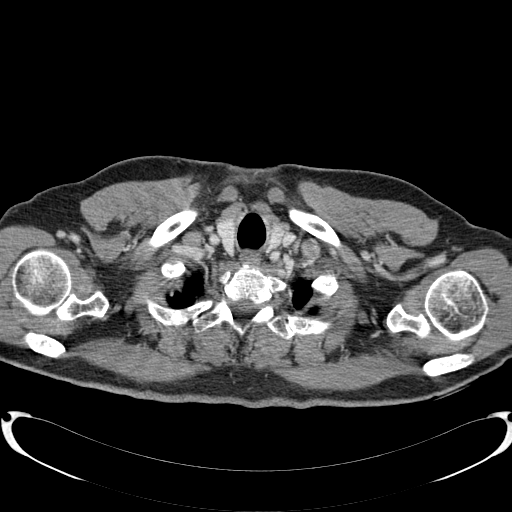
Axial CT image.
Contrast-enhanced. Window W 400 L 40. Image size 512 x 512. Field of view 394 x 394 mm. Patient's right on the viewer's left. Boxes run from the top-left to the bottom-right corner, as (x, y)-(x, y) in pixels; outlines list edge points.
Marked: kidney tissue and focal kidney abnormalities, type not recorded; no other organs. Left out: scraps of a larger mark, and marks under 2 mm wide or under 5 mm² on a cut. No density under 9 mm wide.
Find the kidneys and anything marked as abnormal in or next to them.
This slice is about 25 cm above the level of the kidneys and shows no kidney.